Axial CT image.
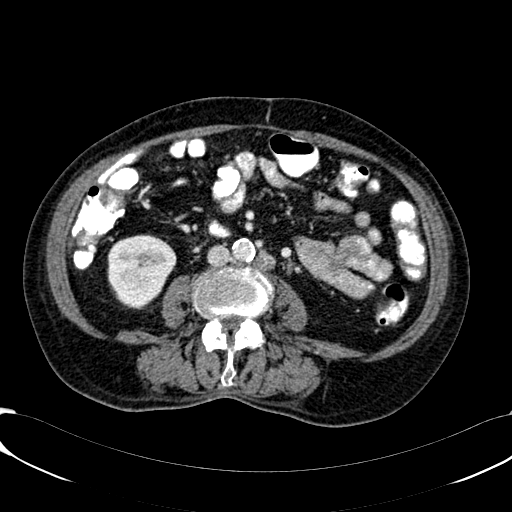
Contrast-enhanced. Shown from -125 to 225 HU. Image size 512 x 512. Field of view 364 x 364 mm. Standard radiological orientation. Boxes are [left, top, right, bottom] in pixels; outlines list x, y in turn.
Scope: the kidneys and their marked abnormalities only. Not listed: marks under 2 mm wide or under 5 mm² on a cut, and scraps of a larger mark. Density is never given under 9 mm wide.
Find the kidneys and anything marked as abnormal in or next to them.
The right renal parenchyma is at [108, 234, 178, 310]; the slice crosses its lower third. No left kidney on this image.
No focal abnormality is marked in the right kidney on this image.